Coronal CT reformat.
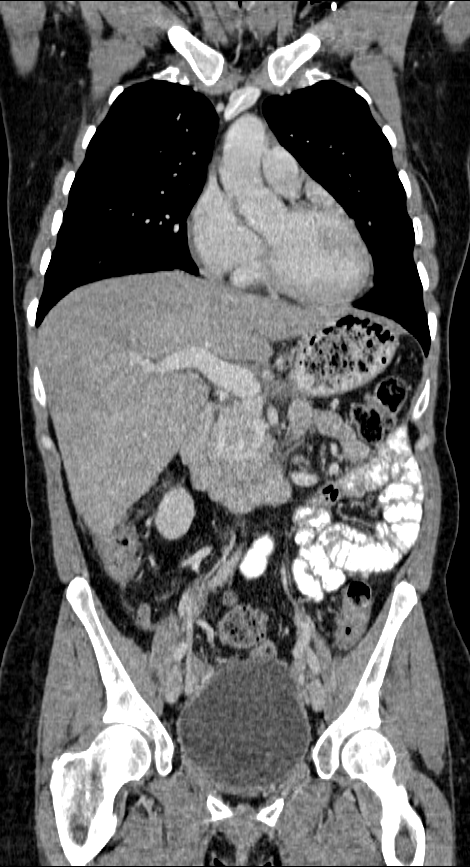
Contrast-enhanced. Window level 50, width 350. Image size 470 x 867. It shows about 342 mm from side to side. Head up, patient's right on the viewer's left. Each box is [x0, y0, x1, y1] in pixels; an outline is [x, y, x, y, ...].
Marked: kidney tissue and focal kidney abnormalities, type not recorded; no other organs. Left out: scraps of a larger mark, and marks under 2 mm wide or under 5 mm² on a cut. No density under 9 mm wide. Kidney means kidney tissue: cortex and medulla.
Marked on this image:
The right renal parenchyma is at [153, 487, 196, 543]. The left kidney is not seen on this cut.
No focal lesion is recorded in the right kidney on this cut.